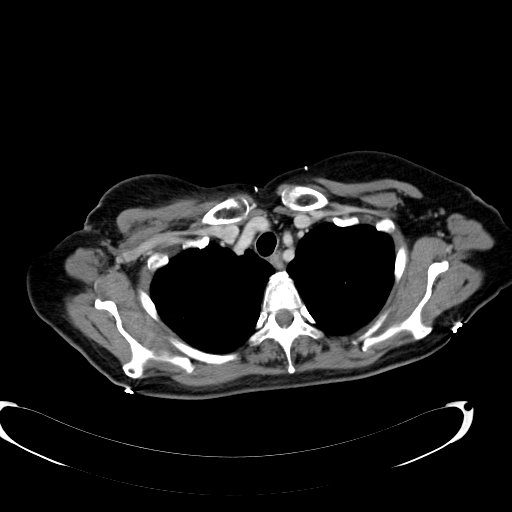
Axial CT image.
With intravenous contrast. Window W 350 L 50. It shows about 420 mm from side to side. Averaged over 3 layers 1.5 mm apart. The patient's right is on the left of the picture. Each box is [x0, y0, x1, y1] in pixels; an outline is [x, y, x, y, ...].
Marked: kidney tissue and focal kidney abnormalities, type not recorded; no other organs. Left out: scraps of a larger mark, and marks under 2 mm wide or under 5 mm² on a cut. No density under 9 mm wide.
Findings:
This slice is roughly 22 cm above the level of the kidneys and shows no kidney.